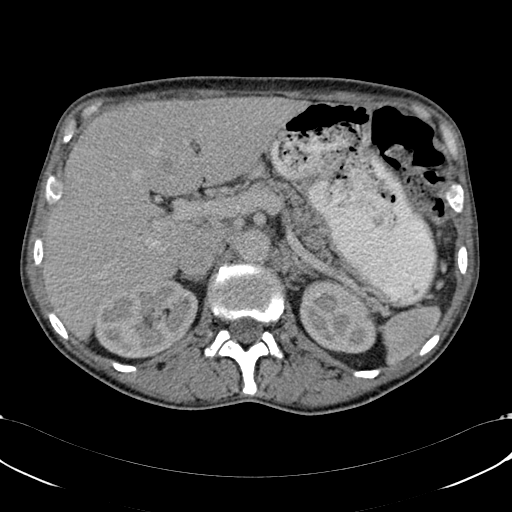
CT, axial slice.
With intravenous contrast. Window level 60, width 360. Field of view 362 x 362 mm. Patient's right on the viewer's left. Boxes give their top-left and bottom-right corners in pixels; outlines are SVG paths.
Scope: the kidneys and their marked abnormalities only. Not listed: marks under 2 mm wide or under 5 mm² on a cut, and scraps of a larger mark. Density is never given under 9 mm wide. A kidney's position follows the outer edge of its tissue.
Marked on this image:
Right kidney tissue: outline M156 282H172L179 285L183 289L190 291L194 295L197 300V314L195 316L194 321L192 322V325H190L181 339L167 348L161 350V352L158 354L145 358H125L121 355L112 353L99 341L95 333V319L102 303L106 298L114 293L125 290H133L138 287Z. Left kidney tissue: outline M315 281L328 282L347 290L356 296L368 308L370 314H368L366 317L368 319L374 322L376 337L371 347L365 350L367 352L344 353L326 349L316 343L306 331L300 317V304L305 288Z; the slice crosses its upper third.
Abnormality of the left kidney, at x1=365 y1=313 x2=372 y2=322; only its edge is cut here.
No focal abnormality is marked in the right kidney on this image.